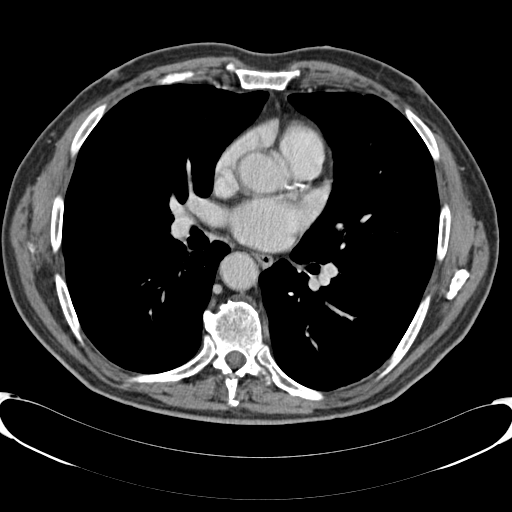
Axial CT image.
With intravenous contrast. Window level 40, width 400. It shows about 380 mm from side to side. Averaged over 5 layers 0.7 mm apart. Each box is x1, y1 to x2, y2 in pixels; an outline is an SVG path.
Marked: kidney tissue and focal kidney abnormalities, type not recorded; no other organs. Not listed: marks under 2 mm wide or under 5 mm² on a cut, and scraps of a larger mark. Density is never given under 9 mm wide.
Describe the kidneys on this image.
This slice is about 13 cm above the level of the kidneys and shows no kidney.